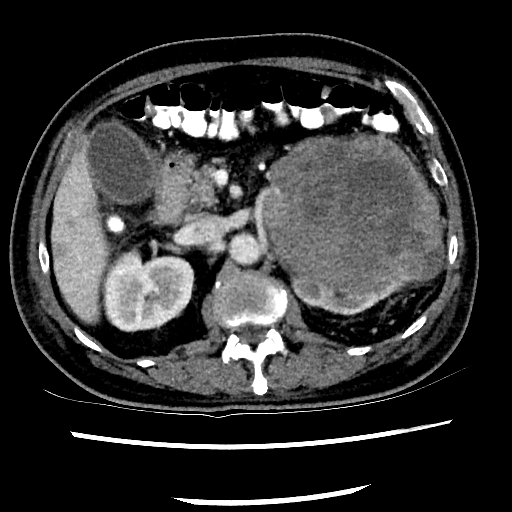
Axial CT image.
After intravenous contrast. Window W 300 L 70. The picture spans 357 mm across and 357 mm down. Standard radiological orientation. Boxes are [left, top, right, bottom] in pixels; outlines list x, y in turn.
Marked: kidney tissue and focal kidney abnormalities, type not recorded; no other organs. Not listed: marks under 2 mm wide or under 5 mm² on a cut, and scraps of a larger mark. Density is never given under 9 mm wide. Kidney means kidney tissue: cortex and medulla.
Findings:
Right kidney tissue: outline [131, 252, 136, 252, 139, 255, 144, 265, 155, 260, 156, 258, 175, 257, 181, 258, 182, 260, 188, 262, 191, 265, 192, 270, 194, 271, 194, 288, 192, 289, 191, 300, 186, 305, 186, 307, 179, 316, 173, 318, 168, 323, 164, 324, 159, 328, 150, 328, 149, 330, 127, 332, 122, 330, 121, 328, 113, 326, 112, 322, 109, 320, 108, 312, 106, 311, 106, 280, 108, 279, 109, 272, 112, 269, 113, 265, 123, 255, 130, 254], cut through its upper third. Left kidney tissue: outline [290, 273, 293, 275, 328, 287, 334, 291, 341, 293, 347, 292, 359, 295, 371, 295, 379, 292, 385, 292, 388, 290, 392, 291, 385, 300, 370, 306, 369, 309, 365, 309, 358, 312, 356, 315, 329, 314, 319, 307, 316, 307, 305, 300, 299, 298, 295, 294, 289, 281].
| Finding and side | Description | Size on this cut | Attenuation | Position |
|---|---|---|---|---|
| lesion, left kidney | - | 141 mm | about 50 HU inside, hypodense to the adjacent parenchyma (75 HU) | outline [354, 135, 383, 135, 386, 139, 393, 141, 402, 148, 410, 157, 423, 186, 437, 201, 441, 213, 441, 235, 442, 246, 444, 250, 444, 270, 440, 277, 437, 279, 410, 285, 407, 287, 398, 287, 393, 290, 380, 292, 372, 295, 358, 295, 346, 292, 340, 293, 333, 291, 327, 287, 292, 275, 288, 270, 284, 269, 278, 257, 274, 253, 267, 238, 265, 230, 262, 226, 263, 196, 269, 188, 268, 170, 271, 165, 278, 159, 292, 152, 299, 144, 305, 142, 307, 139] |
No focal abnormality is marked in the right kidney on this image.